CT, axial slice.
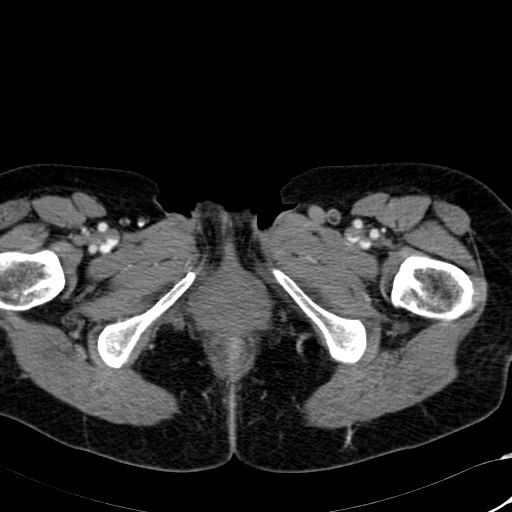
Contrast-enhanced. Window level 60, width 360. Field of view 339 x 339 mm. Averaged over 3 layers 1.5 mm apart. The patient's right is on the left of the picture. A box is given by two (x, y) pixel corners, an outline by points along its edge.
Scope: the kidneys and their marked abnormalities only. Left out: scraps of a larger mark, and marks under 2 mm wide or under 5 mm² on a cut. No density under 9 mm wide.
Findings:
This slice is about 22 cm below the level of the kidney and shows no kidney.